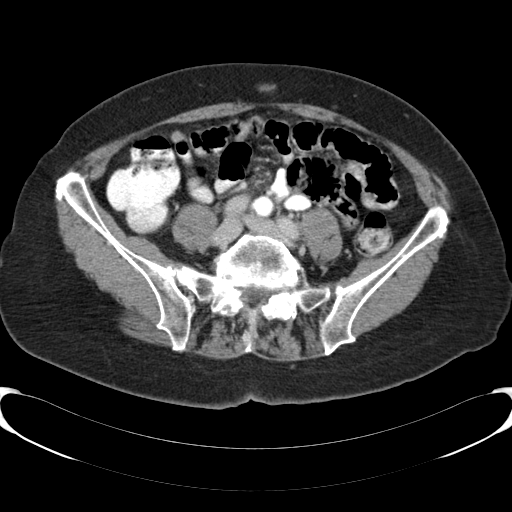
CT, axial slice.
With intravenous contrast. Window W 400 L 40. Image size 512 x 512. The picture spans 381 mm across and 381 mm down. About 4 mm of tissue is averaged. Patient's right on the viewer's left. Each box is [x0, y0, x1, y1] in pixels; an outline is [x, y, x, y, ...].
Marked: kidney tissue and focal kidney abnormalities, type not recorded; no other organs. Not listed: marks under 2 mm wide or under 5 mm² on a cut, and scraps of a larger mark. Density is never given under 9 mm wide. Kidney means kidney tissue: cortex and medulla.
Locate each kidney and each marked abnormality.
The slice lies below the level of the kidneys, by less than 3 cm; no kidney tissue is cut.